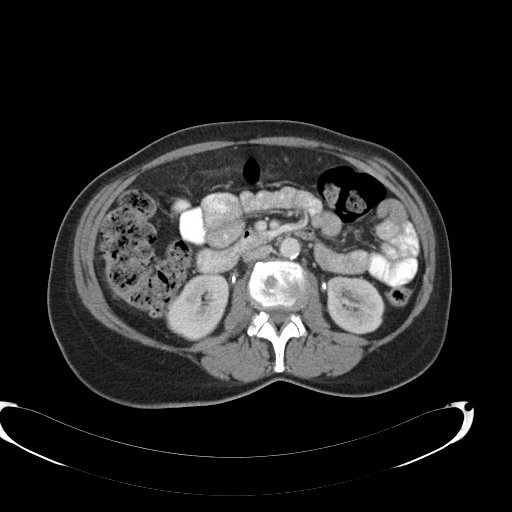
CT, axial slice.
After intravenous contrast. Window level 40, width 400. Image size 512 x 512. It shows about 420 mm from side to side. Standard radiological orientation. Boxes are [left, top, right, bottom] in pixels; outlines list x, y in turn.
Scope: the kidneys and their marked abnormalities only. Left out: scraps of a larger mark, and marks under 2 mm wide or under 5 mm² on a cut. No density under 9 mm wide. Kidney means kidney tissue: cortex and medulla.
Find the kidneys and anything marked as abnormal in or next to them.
Right kidney tissue: outline [204, 273, 215, 273, 225, 278, 228, 286, 227, 305, 222, 317, 211, 333, 199, 339, 190, 339, 182, 334, 173, 331, 170, 328, 169, 314, 175, 300, 184, 288, 193, 279, 199, 276, 207, 275, 203, 275], cut through its lower pole. Left kidney tissue: outline [337, 277, 364, 279, 371, 283, 378, 290, 379, 294, 382, 296, 385, 309, 383, 322, 380, 325, 380, 327, 376, 329, 374, 332, 367, 334, 354, 334, 347, 332, 346, 330, 339, 327, 330, 317, 328, 311, 327, 285, 332, 279].
No focal abnormality is marked in either kidney on this image.